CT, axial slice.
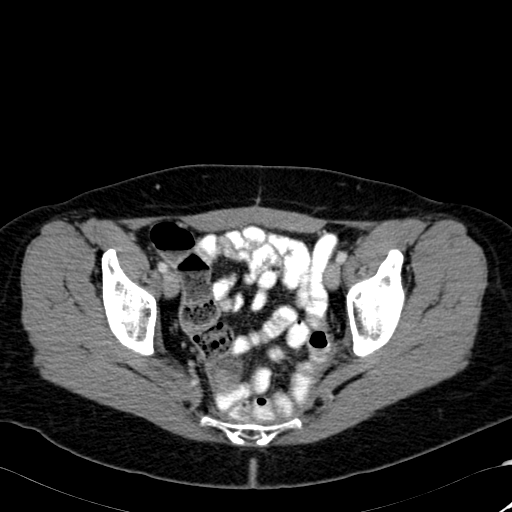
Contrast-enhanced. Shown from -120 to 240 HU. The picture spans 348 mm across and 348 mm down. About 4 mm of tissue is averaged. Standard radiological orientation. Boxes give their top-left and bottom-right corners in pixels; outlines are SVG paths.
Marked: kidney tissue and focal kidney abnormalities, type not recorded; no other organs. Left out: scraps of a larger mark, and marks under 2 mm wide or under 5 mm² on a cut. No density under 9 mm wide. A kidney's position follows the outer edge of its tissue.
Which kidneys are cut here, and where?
The slice lies below the level of the kidneys, by roughly 10 cm; no kidney tissue is cut.
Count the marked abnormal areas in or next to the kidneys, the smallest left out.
None.